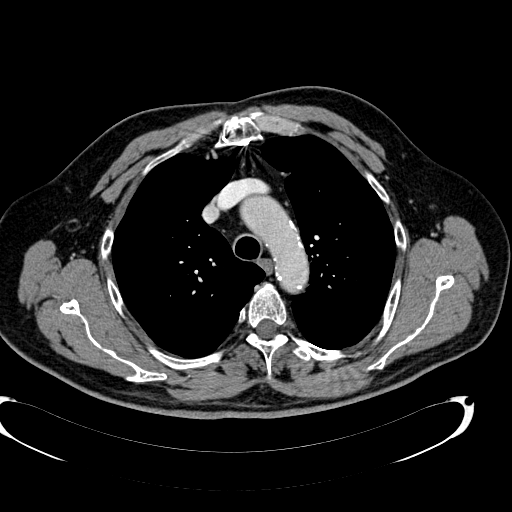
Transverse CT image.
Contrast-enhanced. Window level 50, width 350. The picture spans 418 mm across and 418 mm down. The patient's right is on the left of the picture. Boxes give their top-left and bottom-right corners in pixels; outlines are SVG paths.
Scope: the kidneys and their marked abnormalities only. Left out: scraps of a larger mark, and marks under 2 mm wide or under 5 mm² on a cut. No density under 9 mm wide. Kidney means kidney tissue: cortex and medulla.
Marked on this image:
No kidney is on this slice, which lies about 21 cm above the level of the kidneys.